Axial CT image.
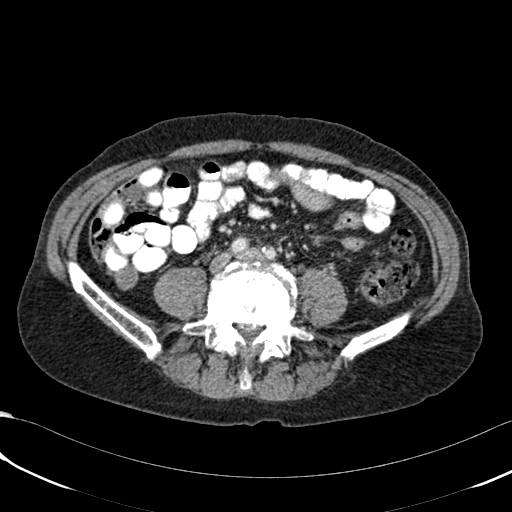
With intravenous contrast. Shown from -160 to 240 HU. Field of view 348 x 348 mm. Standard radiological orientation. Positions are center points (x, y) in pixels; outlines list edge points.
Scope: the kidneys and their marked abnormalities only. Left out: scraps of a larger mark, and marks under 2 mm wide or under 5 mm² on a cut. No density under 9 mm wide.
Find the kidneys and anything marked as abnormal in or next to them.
This slice is less than 3 cm below the level of the kidneys and shows no kidney.